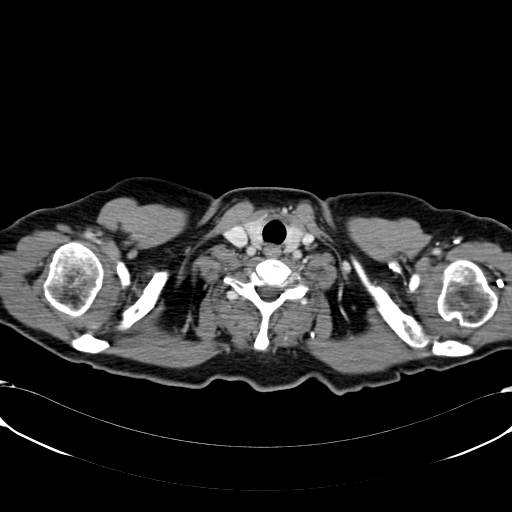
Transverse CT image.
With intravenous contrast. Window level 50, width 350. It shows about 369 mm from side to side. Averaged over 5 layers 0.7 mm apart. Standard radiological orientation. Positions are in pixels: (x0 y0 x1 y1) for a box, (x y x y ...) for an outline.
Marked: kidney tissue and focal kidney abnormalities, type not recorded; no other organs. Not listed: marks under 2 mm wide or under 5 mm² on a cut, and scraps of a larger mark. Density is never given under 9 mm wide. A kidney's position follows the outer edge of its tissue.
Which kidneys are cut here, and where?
The slice lies above the level of the kidneys, by roughly 26 cm; no kidney tissue is cut.
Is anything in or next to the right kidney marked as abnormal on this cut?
No.
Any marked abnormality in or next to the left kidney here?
No.